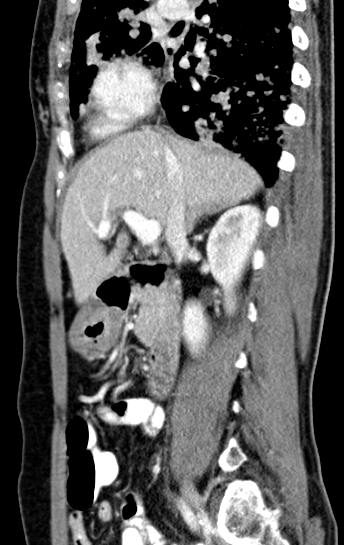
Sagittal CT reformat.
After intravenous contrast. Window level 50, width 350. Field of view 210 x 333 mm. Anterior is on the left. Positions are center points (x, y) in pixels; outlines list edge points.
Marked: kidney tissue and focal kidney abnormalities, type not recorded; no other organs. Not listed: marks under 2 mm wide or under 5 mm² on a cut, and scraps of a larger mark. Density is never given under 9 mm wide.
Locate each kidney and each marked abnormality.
Right kidney tissue: in two parts, outline (191, 302) (197, 302) (201, 306) (207, 320) (204, 341) (201, 347) (195, 351) (191, 350) (186, 344) (182, 323) (184, 310) and outline (242, 205) (253, 205) (262, 213) (260, 232) (238, 284) (235, 305) (233, 309) (228, 310) (225, 305) (224, 291) (216, 280) (209, 266) (207, 245) (211, 232) (221, 216) (224, 213).
No focal lesion is recorded in the right kidney on this cut.